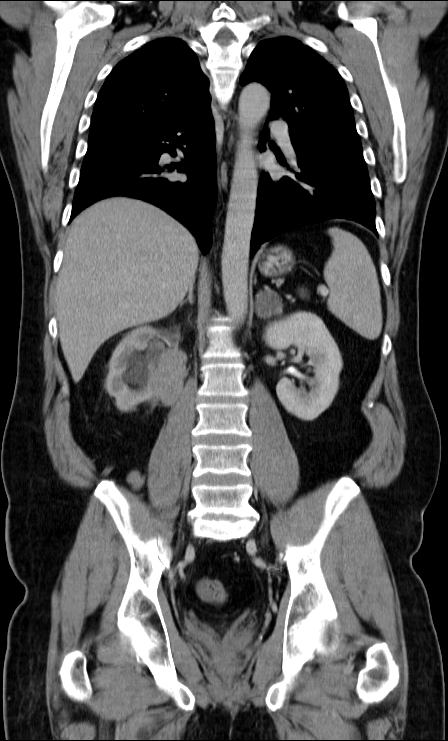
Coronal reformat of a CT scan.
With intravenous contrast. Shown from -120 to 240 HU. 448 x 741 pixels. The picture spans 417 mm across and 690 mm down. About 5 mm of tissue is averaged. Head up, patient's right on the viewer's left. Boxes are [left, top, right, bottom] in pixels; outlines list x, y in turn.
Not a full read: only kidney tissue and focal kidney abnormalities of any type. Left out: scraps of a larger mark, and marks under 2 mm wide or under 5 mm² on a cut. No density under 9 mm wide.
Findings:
Right kidney tissue: in two parts, outline [140, 327, 154, 328, 156, 333, 142, 351, 129, 359, 129, 368, 123, 377, 126, 382, 132, 388, 134, 388, 145, 383, 147, 378, 149, 377, 148, 376, 151, 375, 148, 388, 150, 394, 155, 402, 145, 402, 136, 407, 134, 410, 124, 411, 118, 407, 114, 397, 109, 394, 107, 386, 108, 370, 114, 350, 120, 341, 128, 333] and [168, 381, 186, 404]. Left kidney tissue: outline [299, 312, 312, 314, 322, 319, 341, 355, 341, 370, 338, 381, 339, 388, 336, 390, 333, 399, 316, 419, 310, 421, 302, 420, 291, 414, 279, 399, 277, 394, 277, 385, 279, 381, 282, 379, 294, 380, 296, 381, 296, 385, 299, 388, 305, 388, 306, 391, 309, 393, 311, 391, 311, 382, 312, 377, 314, 375, 312, 372, 313, 367, 309, 362, 309, 358, 305, 356, 302, 351, 298, 351, 292, 346, 288, 346, 285, 349, 274, 349, 268, 344, 265, 339, 267, 334, 267, 329, 269, 327, 277, 322, 292, 317].
The right kidney has a lesion of 52 mm, medial part, outline [170, 349, 178, 349, 182, 353, 186, 365, 186, 376, 176, 393, 171, 397, 170, 400, 172, 402, 161, 403, 160, 401, 155, 401, 150, 395, 148, 389, 149, 380, 151, 376, 151, 371, 153, 371, 157, 367, 155, 366, 155, 361, 157, 361, 165, 352]; about 65 HU inside, close to the kidney tissue beside it (about 55 HU).
The left kidney shows no marked lesion here.